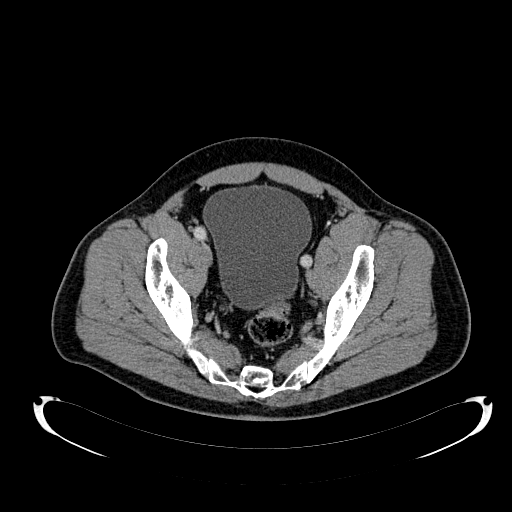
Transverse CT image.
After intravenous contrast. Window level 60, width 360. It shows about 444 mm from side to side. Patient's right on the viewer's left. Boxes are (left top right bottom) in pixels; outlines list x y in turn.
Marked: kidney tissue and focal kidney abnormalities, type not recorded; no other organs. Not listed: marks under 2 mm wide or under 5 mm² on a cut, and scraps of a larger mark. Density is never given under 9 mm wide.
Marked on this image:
This slice is about 12 cm below the level of the kidneys and shows no kidney.